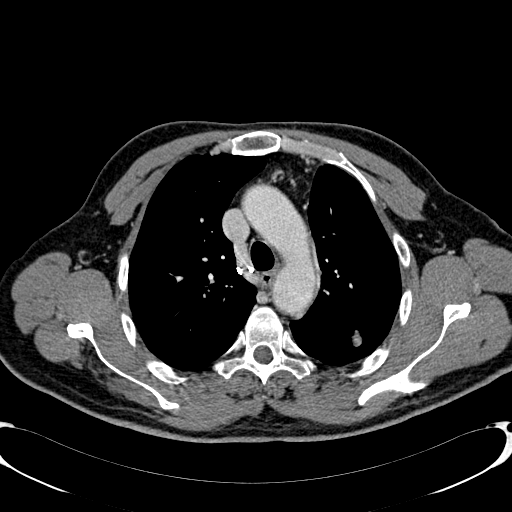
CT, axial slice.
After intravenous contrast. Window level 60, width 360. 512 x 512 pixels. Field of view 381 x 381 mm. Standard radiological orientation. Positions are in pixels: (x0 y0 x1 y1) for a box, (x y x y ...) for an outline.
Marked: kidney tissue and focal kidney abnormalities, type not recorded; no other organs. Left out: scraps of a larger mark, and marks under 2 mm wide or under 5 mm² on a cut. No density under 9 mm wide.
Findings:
This slice is roughly 21 cm above the level of the kidneys and shows no kidney.